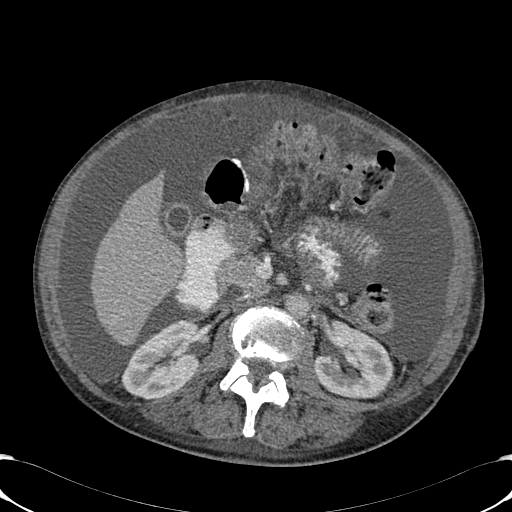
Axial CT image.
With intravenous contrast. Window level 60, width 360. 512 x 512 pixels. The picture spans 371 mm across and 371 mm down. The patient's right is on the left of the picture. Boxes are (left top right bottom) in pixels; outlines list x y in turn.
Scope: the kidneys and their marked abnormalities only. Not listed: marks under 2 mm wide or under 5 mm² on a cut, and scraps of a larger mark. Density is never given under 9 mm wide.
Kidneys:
The right renal parenchyma is at (120 320 201 401), at the level of its middle third. Left kidney tissue: (314 319 395 400), cut through its middle third.
No focal abnormality is marked in either kidney on this image.